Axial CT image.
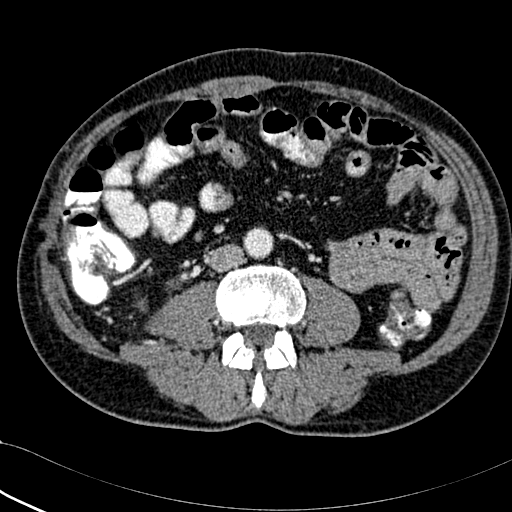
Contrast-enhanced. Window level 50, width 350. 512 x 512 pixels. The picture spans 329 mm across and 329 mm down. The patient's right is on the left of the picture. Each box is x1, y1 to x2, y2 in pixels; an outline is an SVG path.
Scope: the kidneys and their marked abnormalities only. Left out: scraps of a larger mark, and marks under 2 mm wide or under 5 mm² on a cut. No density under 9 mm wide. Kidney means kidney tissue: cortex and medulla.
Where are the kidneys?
On the right, this cut meets only the lesion; it joins the kidney tissue on other slices. The left kidney is not seen on this cut.
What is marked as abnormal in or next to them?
Right renal lesion, at x1=137 y1=299 x2=149 y2=312; only its edge is cut here.